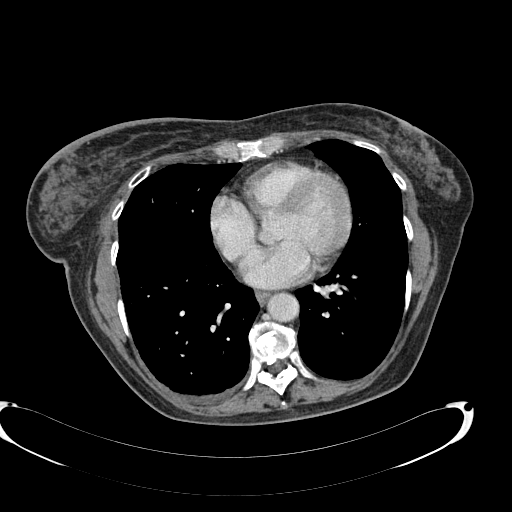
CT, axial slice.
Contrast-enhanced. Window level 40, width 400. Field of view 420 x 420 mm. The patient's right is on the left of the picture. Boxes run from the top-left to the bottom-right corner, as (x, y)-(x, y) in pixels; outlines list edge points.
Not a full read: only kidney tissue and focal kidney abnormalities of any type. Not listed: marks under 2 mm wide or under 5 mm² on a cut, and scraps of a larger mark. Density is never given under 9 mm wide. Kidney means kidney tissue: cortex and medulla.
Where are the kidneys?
The slice lies above the level of the kidneys, by about 9 cm; no kidney tissue is cut.
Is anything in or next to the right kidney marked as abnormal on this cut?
No.
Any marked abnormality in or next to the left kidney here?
No.